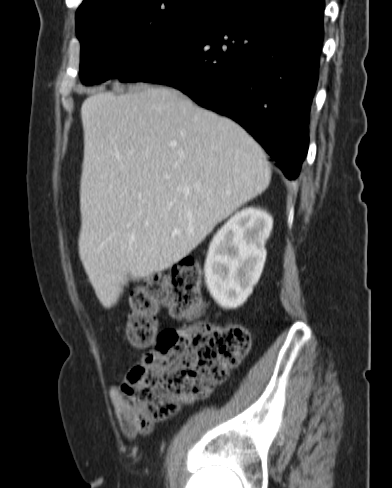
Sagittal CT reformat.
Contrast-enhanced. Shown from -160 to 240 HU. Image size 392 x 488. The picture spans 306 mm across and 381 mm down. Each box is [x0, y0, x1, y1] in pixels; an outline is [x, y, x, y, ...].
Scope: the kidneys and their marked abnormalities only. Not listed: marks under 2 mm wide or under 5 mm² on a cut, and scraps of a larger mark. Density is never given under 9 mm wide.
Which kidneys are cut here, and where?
Right kidney tissue: outline [249, 207, 261, 209, 269, 213, 273, 219, 273, 226, 269, 237, 265, 243, 266, 255, 264, 267, 261, 272, 259, 282, 256, 284, 249, 297, 243, 304, 233, 309, 228, 309, 220, 306, 210, 294, 205, 279, 205, 261, 211, 241, 218, 230, 235, 213].
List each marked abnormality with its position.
None to list on this cut.